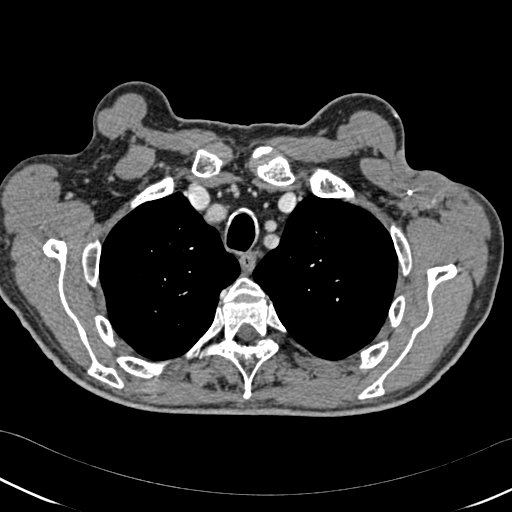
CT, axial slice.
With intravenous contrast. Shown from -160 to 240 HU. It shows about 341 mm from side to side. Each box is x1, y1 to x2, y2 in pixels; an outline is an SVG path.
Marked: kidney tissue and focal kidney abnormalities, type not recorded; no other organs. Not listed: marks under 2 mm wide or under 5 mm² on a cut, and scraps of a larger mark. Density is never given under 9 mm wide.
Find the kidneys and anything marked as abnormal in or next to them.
No kidney is on this slice, which lies roughly 21 cm above the level of the kidneys.